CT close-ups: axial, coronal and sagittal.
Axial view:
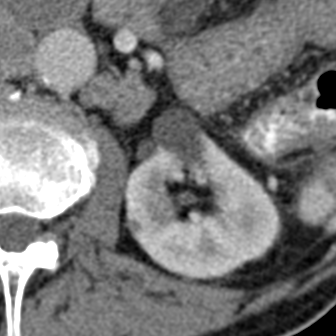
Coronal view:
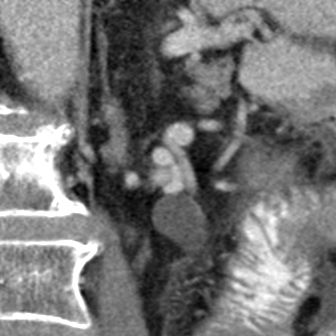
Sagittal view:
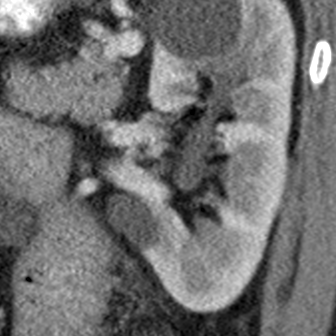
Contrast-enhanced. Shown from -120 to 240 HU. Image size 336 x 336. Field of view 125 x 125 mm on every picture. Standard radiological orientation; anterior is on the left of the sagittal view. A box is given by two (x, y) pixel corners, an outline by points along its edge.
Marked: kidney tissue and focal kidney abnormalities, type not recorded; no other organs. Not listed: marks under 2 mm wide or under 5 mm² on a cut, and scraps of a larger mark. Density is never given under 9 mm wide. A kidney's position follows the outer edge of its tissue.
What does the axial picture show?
Left kidney tissue: outline (199, 128) (205, 131) (223, 153) (229, 155) (257, 180) (269, 195) (277, 210) (279, 218) (278, 237) (270, 250) (261, 259) (249, 263) (245, 267) (230, 275) (217, 278) (185, 277) (160, 267) (137, 243) (134, 233) (138, 230) (138, 224) (135, 221) (129, 221) (126, 212) (126, 192) (129, 180) (134, 171) (138, 169) (144, 161) (147, 161) (157, 152) (158, 145) (173, 151) (181, 161) (195, 161) (201, 156) (202, 153).
Focal abnormality of the left kidney, at (126, 219)-(141, 235); under 5 mm on this cut. Focal abnormality of the left kidney, anterior part, 22 mm, outline (171, 109) (185, 109) (195, 116) (202, 143) (202, 155) (196, 161) (182, 162) (178, 160) (172, 151) (162, 148) (156, 141) (154, 132) (155, 121) (163, 112); mean about 10 HU, close to water in density.
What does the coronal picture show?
No left kidney tissue is outlined on this cut, only the focal abnormality.
The left kidney has a focal abnormality of 25 mm, outline (176, 193) (186, 193) (191, 196) (197, 206) (198, 216) (203, 222) (206, 234) (206, 248) (195, 254) (184, 253) (171, 236) (162, 233) (155, 228) (153, 220) (155, 215) (154, 209) (158, 202) (164, 196).
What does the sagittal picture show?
Left kidney tissue: outline (243, 0) (283, 0) (297, 37) (290, 130) (286, 141) (286, 180) (277, 215) (267, 237) (261, 260) (252, 278) (238, 298) (230, 305) (218, 312) (198, 314) (185, 310) (169, 296) (156, 276) (153, 268) (147, 261) (144, 252) (159, 242) (158, 235) (161, 224) (160, 221) (149, 211) (146, 201) (148, 200) (171, 206) (186, 228) (192, 232) (197, 230) (202, 224) (213, 219) (217, 215) (218, 211) (215, 203) (224, 195) (224, 169) (229, 161) (228, 157) (222, 149) (220, 130) (224, 124) (228, 123) (232, 119) (233, 116) (232, 111) (227, 105) (227, 95) (230, 91) (241, 86) (249, 78) (249, 77) (245, 73) (239, 71) (200, 72) (198, 74) (197, 85) (191, 93) (192, 103) (190, 107) (178, 113) (162, 113) (156, 110) (155, 105) (147, 95) (147, 80) (151, 73) (151, 40) (156, 40) (167, 53) (180, 58) (200, 58) (211, 53) (230, 48) (238, 41) (240, 36) (242, 28) (cut off by the picture's edge).
Focal abnormality of the left kidney, anterior lower pole, 24 mm, outline (121, 193) (137, 194) (146, 202) (151, 213) (160, 219) (161, 229) (158, 238) (159, 244) (157, 246) (147, 250) (135, 250) (124, 234) (114, 230) (110, 223) (107, 209) (111, 199). Focal abnormality of the left kidney, outline (153, 0) (243, 0) (242, 29) (238, 42) (232, 48) (215, 52) (202, 58) (179, 58) (168, 54) (160, 47) (150, 34) (149, 19) (153, 7); cut off by the picture's edge.
The focal abnormality at (152, 107)-(204, 164) (axial), (151, 191)-(208, 256) (coronal) and (105, 191)-(163, 253) (sagittal) is one and the same: left kidney, anterior lower pole, 20 mm wide, 20 mm deep and 23 mm tall on these cuts.